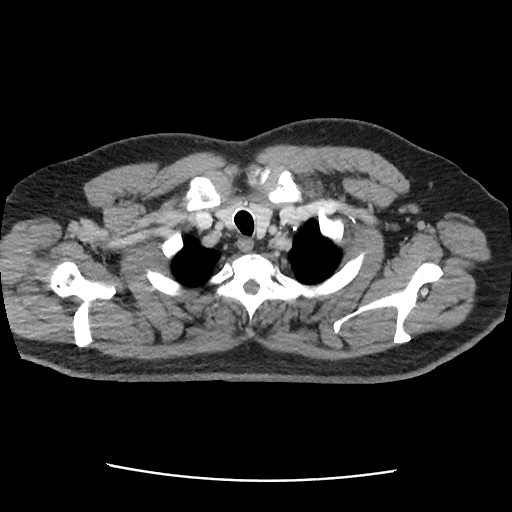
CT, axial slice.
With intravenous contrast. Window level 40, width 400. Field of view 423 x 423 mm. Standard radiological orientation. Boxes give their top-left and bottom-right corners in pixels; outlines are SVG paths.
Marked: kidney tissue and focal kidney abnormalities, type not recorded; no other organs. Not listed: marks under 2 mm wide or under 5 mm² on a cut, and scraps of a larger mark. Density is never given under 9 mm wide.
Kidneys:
No kidney is on this slice, which lies roughly 26 cm above the level of the kidneys.